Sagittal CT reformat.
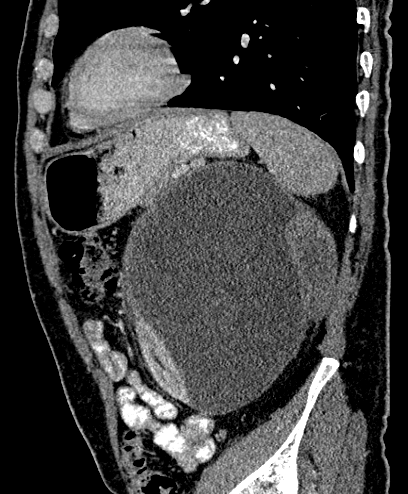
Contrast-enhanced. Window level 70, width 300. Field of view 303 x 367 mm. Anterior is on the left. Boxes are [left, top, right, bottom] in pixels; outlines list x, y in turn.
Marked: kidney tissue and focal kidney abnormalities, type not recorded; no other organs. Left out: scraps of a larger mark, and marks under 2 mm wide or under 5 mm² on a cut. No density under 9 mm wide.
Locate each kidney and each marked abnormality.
Left kidney tissue: in two parts, outline [122, 283, 133, 292, 131, 304, 134, 310, 139, 315, 142, 322, 158, 335, 166, 349, 170, 360, 175, 364, 174, 367, 184, 382, 185, 391, 187, 393, 186, 396, 188, 398, 189, 405, 177, 401, 161, 387, 153, 376, 142, 352, 138, 332, 132, 318, 132, 311, 128, 308, 124, 298] and outline [289, 196, 292, 196, 312, 210, 327, 224, 334, 241, 336, 252, 338, 274, 335, 287, 331, 292, 324, 307, 307, 329, 306, 333, 304, 331, 306, 326, 306, 322, 301, 315, 302, 283, 296, 272, 290, 251, 289, 237, 292, 226, 293, 204].
[{"finding": "focal lesion", "kidney": "left", "size": "189 x 140 mm", "density": "mean about 15 HU, hypodense to the adjacent parenchyma (55 HU)", "location": "outline [221, 161, 245, 163, 247, 165, 258, 168, 270, 174, 274, 179, 272, 181, 274, 185, 285, 192, 291, 199, 293, 203, 293, 222, 289, 239, 290, 250, 296, 271, 302, 281, 301, 314, 307, 323, 302, 340, 296, 349, 295, 355, 284, 370, 260, 394, 259, 397, 236, 410, 224, 413, 222, 415, 207, 415, 190, 407, 188, 399, 186, 397, 183, 382, 176, 372, 174, 365, 170, 362, 166, 350, 159, 340, 158, 336, 141, 322, 139, 316, 131, 306, 133, 294, 122, 282, 122, 266, 127, 243, 134, 226, 151, 206, 157, 193, 161, 188, 170, 181, 196, 168, 208, 163]"}]